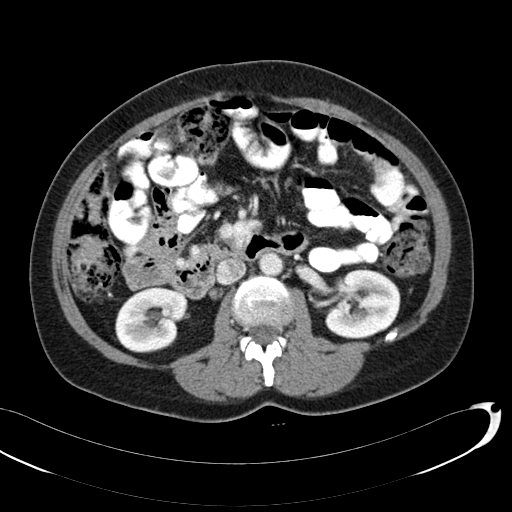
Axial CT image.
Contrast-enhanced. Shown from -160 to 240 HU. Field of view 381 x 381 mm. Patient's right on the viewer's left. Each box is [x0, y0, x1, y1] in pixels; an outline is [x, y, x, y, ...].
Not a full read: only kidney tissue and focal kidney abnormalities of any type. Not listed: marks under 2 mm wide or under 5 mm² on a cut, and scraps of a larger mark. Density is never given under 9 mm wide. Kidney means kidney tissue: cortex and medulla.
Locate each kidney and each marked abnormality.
Right kidney [114, 286, 189, 353]. Left kidney [325, 267, 402, 339], at the level of its mid portion.
No lesion is recorded in either kidney on this cut.